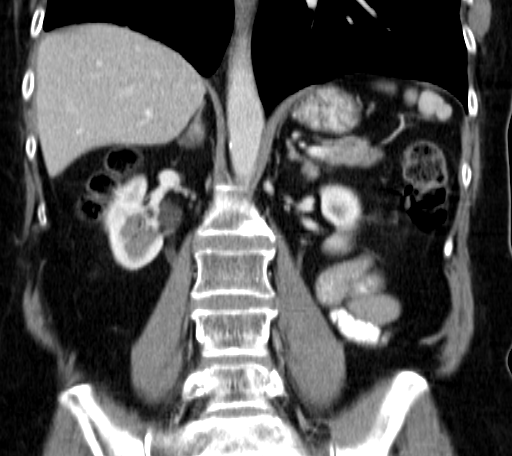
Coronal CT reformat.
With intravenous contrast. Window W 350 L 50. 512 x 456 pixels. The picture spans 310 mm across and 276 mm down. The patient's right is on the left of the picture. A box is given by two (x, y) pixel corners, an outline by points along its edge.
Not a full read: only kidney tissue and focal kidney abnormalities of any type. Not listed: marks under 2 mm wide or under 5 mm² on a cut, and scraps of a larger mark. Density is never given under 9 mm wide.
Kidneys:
The right renal parenchyma is at (104, 177)-(166, 272). Left kidney tissue: (319, 182)-(362, 251).
No focal abnormality is marked in either kidney on this image.